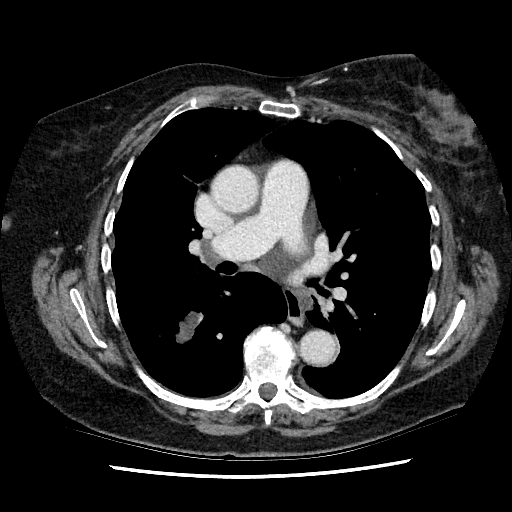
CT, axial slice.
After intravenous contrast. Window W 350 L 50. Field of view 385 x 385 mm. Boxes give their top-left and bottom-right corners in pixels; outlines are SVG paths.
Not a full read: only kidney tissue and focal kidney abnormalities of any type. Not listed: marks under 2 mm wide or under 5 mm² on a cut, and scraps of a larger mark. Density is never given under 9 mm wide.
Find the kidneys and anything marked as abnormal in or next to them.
This slice is roughly 9 cm above the level of the kidneys and shows no kidney.